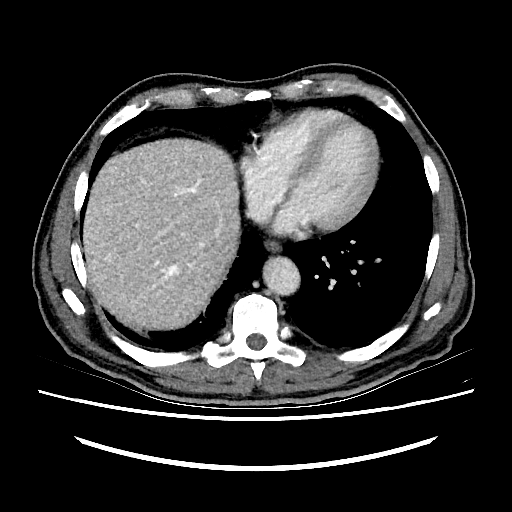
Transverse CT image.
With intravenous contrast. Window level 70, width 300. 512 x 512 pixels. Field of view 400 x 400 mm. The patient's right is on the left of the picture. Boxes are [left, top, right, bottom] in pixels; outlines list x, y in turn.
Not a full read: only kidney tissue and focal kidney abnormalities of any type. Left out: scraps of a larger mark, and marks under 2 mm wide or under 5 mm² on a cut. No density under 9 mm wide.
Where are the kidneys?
This slice is roughly 6 cm above the level of the kidneys and shows no kidney.
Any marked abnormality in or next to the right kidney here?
No.
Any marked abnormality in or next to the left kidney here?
No.